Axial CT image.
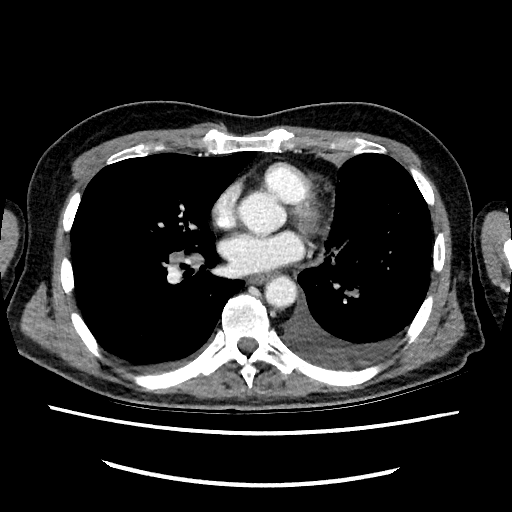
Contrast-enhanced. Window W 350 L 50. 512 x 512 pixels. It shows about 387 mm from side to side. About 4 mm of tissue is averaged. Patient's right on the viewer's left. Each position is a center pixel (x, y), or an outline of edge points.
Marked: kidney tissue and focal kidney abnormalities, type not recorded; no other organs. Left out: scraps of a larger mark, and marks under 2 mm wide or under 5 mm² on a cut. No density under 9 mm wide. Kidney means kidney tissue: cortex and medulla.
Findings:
No kidney is on this slice, which lies about 12 cm above the level of the kidney.